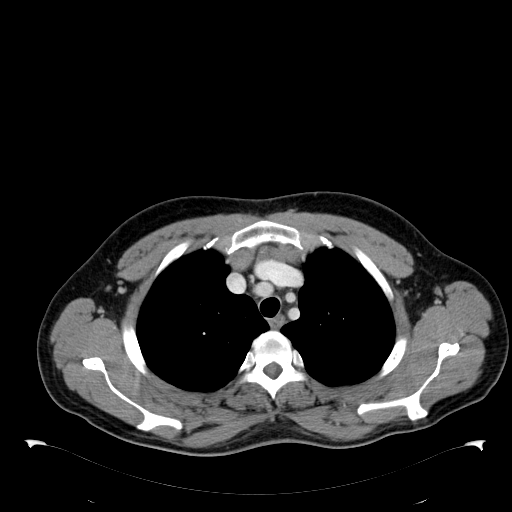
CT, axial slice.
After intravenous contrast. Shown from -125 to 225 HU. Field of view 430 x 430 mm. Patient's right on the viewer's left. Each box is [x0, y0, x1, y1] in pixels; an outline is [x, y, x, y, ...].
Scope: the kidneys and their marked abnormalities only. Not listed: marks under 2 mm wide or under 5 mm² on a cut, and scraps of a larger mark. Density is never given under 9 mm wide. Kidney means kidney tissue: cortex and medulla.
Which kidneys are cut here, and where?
No kidney is on this slice, which lies about 22 cm above the level of the kidneys.
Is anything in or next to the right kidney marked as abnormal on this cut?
No.
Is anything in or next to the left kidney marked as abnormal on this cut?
No.